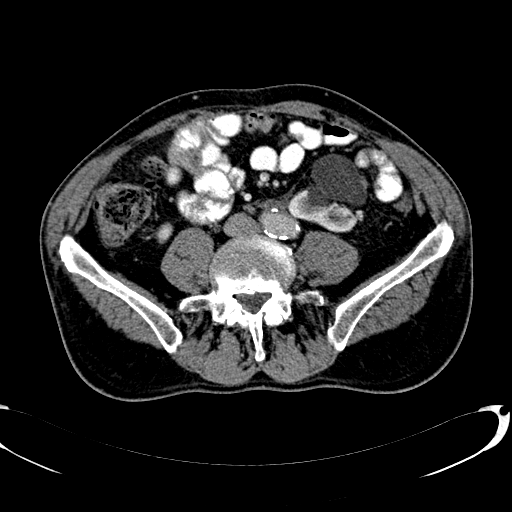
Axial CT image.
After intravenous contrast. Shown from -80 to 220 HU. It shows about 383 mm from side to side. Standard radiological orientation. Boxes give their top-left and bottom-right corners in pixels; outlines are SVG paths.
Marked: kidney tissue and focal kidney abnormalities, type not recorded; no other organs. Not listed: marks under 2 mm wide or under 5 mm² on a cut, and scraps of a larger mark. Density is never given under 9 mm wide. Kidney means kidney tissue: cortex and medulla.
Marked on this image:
Right kidney tissue: x1=153 y1=220 x2=176 y2=247, at the level of its lower third. Left kidney tissue: x1=286 y1=189 x2=359 y2=234.
Left renal abnormality, at x1=346 y1=214 x2=353 y2=219; seen only at its margin on this cut.
The right kidney shows no marked abnormality here.